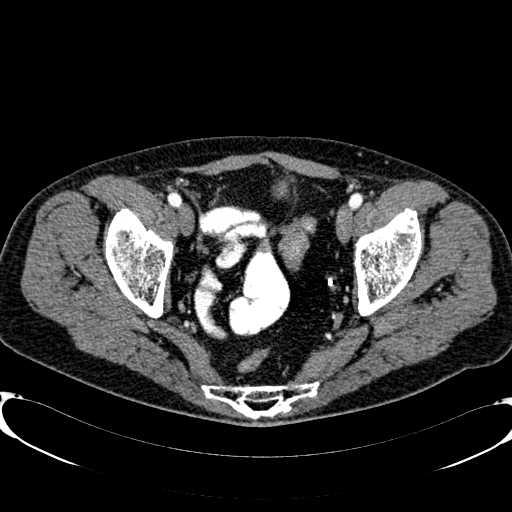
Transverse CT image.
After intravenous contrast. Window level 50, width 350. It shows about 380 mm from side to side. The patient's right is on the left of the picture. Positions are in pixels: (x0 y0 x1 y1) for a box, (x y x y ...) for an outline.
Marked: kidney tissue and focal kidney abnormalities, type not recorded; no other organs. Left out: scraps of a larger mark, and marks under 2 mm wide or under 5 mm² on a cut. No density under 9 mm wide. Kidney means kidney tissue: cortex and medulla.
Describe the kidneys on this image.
The slice lies below the level of the kidneys, by roughly 16 cm; no kidney tissue is cut.